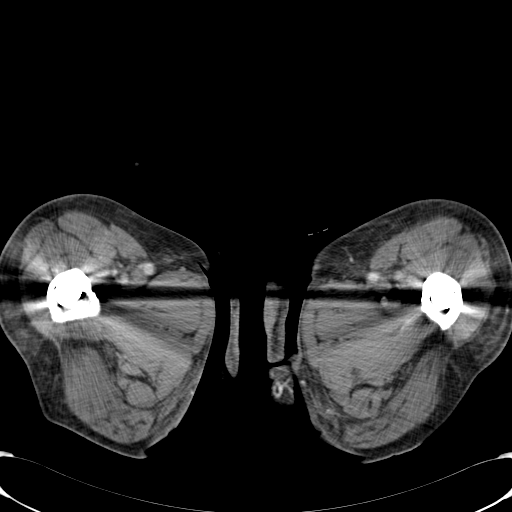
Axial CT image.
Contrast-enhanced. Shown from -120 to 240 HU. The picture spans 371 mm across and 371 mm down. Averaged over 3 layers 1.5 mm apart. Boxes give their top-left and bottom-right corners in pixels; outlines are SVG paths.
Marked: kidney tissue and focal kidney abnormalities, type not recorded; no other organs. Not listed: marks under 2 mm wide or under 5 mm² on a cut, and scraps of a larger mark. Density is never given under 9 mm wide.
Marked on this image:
No kidney is on this slice, which lies roughly 24 cm below the level of the kidneys.